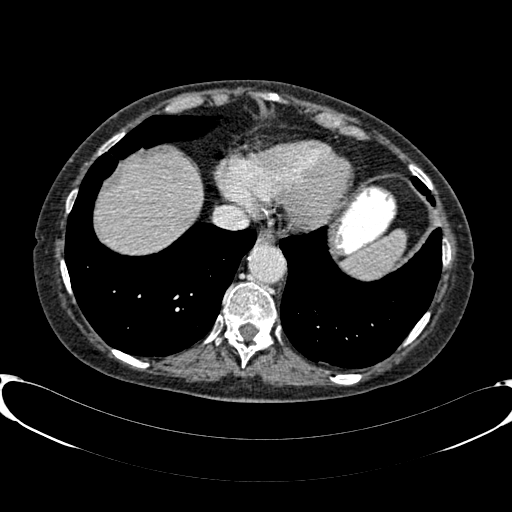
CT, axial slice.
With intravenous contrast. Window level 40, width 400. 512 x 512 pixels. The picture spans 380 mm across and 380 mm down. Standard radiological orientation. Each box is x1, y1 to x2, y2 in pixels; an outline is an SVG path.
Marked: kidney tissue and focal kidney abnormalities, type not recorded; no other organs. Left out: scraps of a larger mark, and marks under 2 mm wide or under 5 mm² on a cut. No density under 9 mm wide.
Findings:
No kidney is on this slice, which lies about 9 cm above the level of the kidney.